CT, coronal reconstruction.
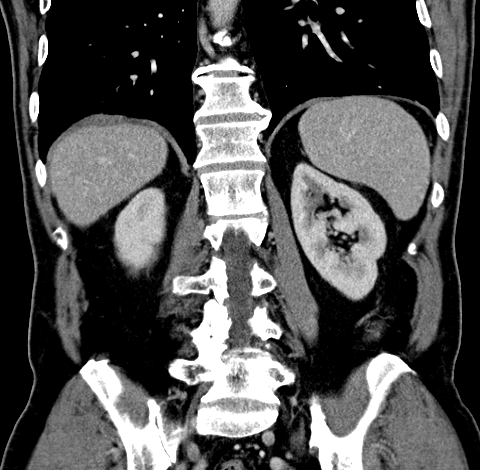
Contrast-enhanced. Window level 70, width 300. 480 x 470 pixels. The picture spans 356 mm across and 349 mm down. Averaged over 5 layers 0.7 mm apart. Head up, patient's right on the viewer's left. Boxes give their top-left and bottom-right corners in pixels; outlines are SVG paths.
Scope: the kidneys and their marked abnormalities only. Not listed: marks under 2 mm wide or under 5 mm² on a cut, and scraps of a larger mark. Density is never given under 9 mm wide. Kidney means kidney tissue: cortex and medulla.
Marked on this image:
The right renal parenchyma is at x1=113 y1=186 x2=167 y2=273. Left kidney tissue: x1=289 y1=161 x2=388 y2=301.
No focal lesion is recorded in either kidney on this cut.